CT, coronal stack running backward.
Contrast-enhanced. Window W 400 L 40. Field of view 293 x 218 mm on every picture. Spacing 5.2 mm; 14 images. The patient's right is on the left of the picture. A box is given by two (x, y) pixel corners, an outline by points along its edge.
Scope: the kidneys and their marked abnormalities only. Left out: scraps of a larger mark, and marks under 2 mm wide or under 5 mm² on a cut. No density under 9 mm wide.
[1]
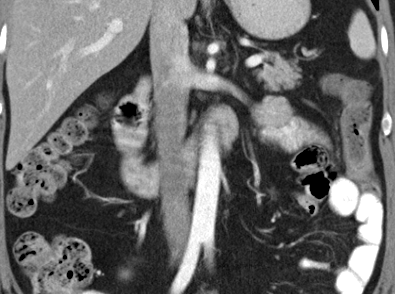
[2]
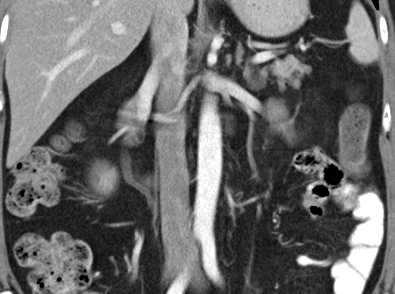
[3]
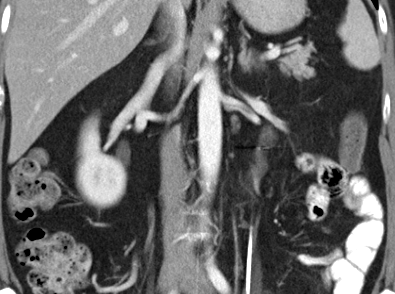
The right kidney comes into view on image 2. On image 3, right kidney (76, 119)-(128, 209). Images 1 to 3: no focal lesion recorded.
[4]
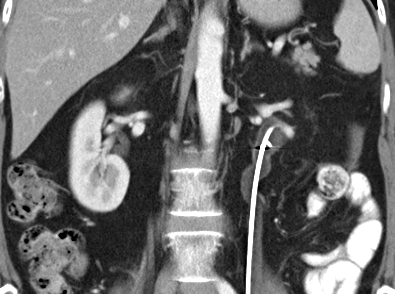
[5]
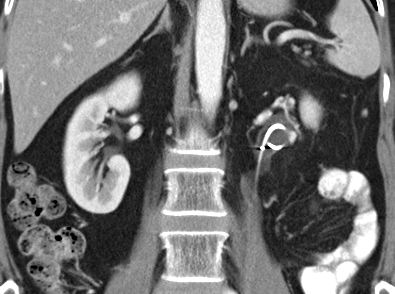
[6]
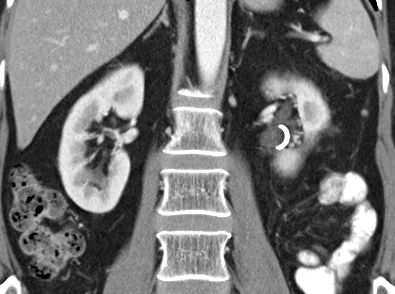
The left kidney comes into view on image 5. On image 6, right kidney (57, 63)-(146, 216) and left kidney (261, 74)-(332, 178). Images 4 to 6: no focal lesion recorded.
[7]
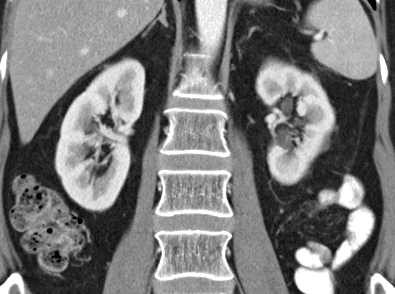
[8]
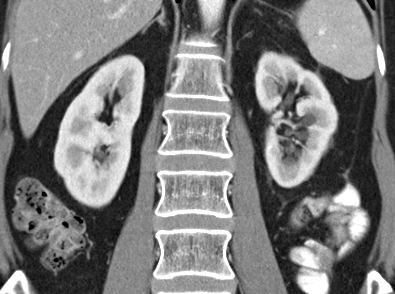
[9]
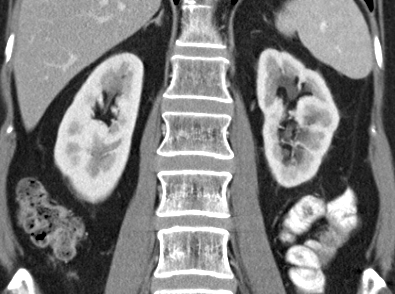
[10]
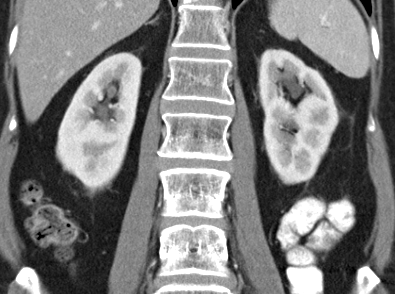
On image 9, right kidney (52, 50)-(145, 204) and left kidney (255, 46)-(341, 189). No focal lesion is marked on images 7 to 10.
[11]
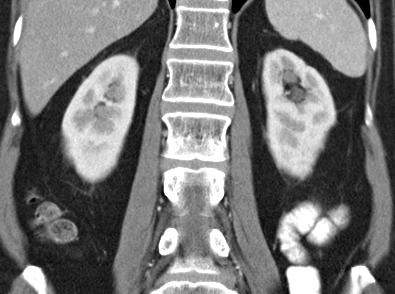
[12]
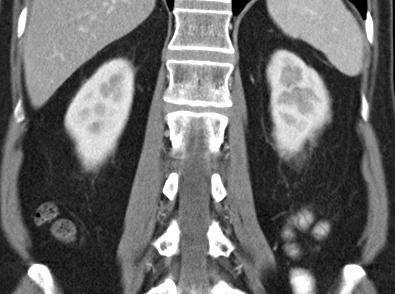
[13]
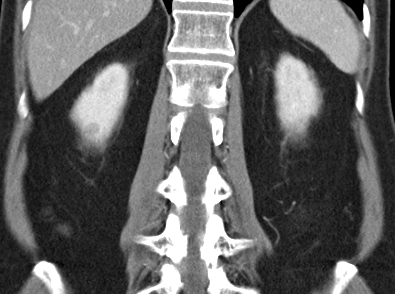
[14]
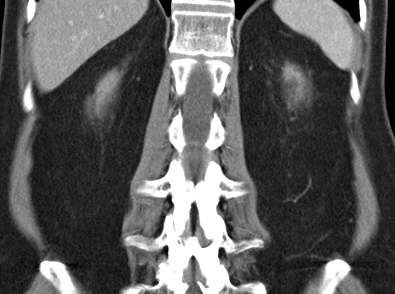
On image 12, right kidney (64, 57)-(136, 170) and left kidney (265, 48)-(332, 156). Images 11 to 14: no focal lesion recorded. The left kidney ends on image 13. Right kidney: last seen on image 13.
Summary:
Right kidney: about 12.5 cm long, about 180 mL of kidney tissue, no marked focal lesions.
The left kidney measures about 10.5 cm from pole to pole (tissue volume about 120 mL), with no marked focal lesions.